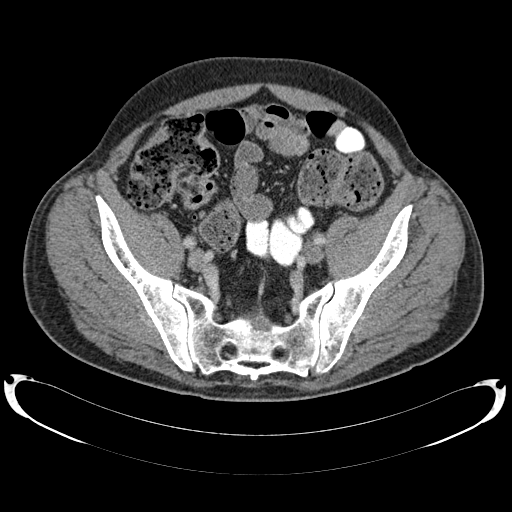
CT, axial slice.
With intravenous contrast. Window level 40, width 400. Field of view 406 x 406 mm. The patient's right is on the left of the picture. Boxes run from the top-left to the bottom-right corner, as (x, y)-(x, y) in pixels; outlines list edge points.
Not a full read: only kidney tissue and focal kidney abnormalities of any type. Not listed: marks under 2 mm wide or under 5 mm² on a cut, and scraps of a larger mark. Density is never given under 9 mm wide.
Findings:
The slice lies below the level of the kidneys, by about 10 cm; no kidney tissue is cut.